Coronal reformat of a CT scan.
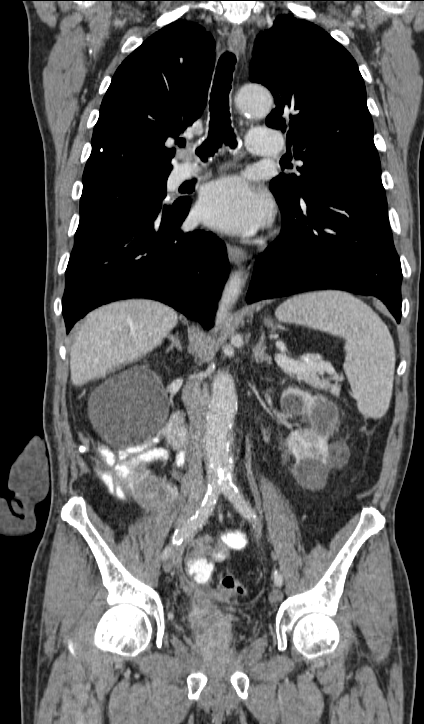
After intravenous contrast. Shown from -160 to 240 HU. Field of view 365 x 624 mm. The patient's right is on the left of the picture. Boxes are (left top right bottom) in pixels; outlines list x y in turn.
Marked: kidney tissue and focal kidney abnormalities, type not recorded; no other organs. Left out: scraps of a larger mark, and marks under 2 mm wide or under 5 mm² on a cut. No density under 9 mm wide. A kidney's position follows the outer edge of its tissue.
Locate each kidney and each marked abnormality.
On the right, this cut meets only the focal lesion; it joins the kidney tissue on other slices. Left kidney tissue: outline (292 387 303 388 310 395 317 395 319 397 330 397 329 401 318 401 317 408 312 408 310 412 314 421 312 428 316 434 321 437 327 437 333 433 334 437 331 438 334 438 335 441 332 444 326 456 327 465 322 463 321 455 320 458 304 458 298 463 294 472 291 473 290 470 294 464 294 462 289 452 289 449 285 444 285 439 294 428 301 427 303 418 298 415 302 411 304 403 301 399 301 395 297 392 288 394 280 400 283 392 288 388).
[{"finding": "focal lesion", "kidney": "right", "size": "76 mm", "density": "attenuation near 15 HU, near water density", "location": "outline (131 366 143 366 148 369 151 369 159 376 167 397 169 414 167 420 152 441 142 444 140 446 129 448 126 451 116 451 118 449 117 448 109 446 101 440 101 437 93 427 88 416 88 401 90 395 96 387 102 385 104 381 113 374 125 371)"},
{"finding": "focal lesion", "kidney": "left", "site": "medial part", "size": "15 mm", "location": "(277 441 291 459)"},
{"finding": "focal lesion", "kidney": "left", "site": "medial part", "size": "20 mm", "density": "mean about 5 HU, hypodense to the adjacent parenchyma (80 HU)", "location": "(279 391 305 415)"},
{"finding": "focal lesion", "kidney": "left", "site": "lateral lower pole", "size": "54 mm", "density": "average density 15 HU, hypodense to the adjacent parenchyma (95 HU)", "location": "outline (334 441 343 441 344 444 347 444 350 449 350 460 348 463 343 468 330 467 327 470 328 475 326 478 326 484 323 489 319 491 309 491 307 489 302 489 292 475 297 463 302 458 319 458 322 455 322 462 325 464 326 455 331 444)"},
{"finding": "focal lesion", "kidney": "left", "site": "lateral part", "size": "33 mm", "density": "average density 20 HU, hypodense to the adjacent parenchyma (75 HU)", "location": "(309 399 339 438)"}]